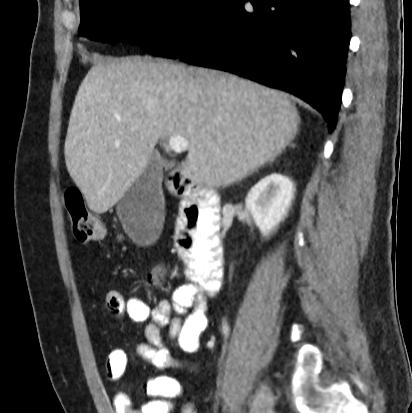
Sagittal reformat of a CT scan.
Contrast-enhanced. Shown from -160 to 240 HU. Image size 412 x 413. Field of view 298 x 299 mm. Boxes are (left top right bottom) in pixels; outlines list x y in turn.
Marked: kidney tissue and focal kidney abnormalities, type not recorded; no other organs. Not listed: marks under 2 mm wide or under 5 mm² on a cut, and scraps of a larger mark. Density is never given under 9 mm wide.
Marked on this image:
The right renal parenchyma is at (244 172 295 233).
No focal lesion is recorded in the right kidney on this cut.